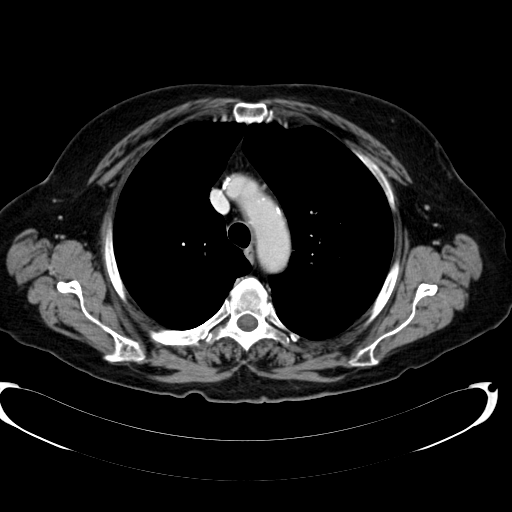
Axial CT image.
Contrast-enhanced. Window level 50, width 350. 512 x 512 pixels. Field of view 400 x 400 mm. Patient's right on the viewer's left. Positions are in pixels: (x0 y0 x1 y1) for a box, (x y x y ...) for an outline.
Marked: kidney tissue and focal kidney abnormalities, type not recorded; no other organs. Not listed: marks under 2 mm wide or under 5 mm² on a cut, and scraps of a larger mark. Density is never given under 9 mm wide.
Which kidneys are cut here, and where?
No kidney is on this slice, which lies roughly 23 cm above the level of the kidneys.
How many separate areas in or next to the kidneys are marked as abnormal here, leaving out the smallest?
None.